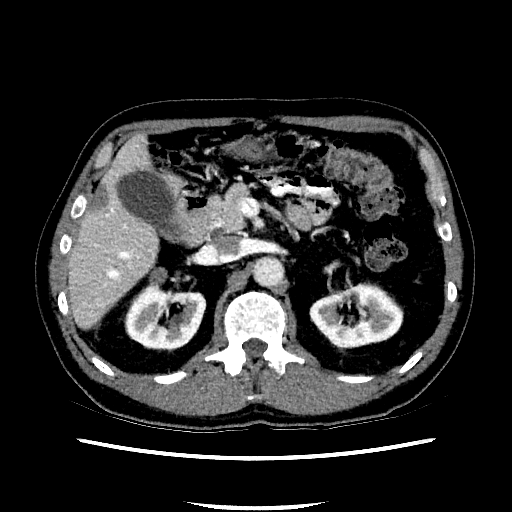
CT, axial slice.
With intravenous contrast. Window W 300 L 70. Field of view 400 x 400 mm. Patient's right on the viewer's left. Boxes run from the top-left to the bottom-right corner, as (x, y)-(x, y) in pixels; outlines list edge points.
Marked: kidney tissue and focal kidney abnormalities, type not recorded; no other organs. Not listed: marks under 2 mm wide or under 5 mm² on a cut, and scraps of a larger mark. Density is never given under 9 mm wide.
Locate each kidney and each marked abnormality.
Right kidney tissue: outline (150, 286) (157, 286) (162, 292) (167, 294) (198, 293) (205, 298) (206, 308) (204, 315) (202, 316) (201, 324) (198, 327) (196, 333) (193, 335) (193, 337) (185, 345) (174, 349) (150, 349) (138, 343) (136, 340) (132, 339) (131, 336) (128, 334) (127, 315) (129, 308) (133, 304) (133, 301) (147, 287). Left kidney tissue: outline (358, 284) (369, 284) (373, 287) (378, 287) (387, 294) (390, 299) (396, 303) (399, 309) (401, 310) (402, 324) (399, 327) (396, 334) (394, 334) (392, 337) (388, 339) (382, 340) (381, 342) (365, 344) (364, 346) (358, 347) (340, 348) (330, 342) (329, 339) (317, 328) (311, 319) (311, 307) (316, 301) (320, 300) (321, 298) (327, 297) (330, 294) (343, 293) (347, 289) (355, 287).
17 x 13 mm abnormality of the right kidney, anterior part, at (148, 266)-(168, 287); about 45 HU inside, lower than the kidney tissue beside it (about 170 HU).
No abnormality is recorded in the left kidney on this cut.